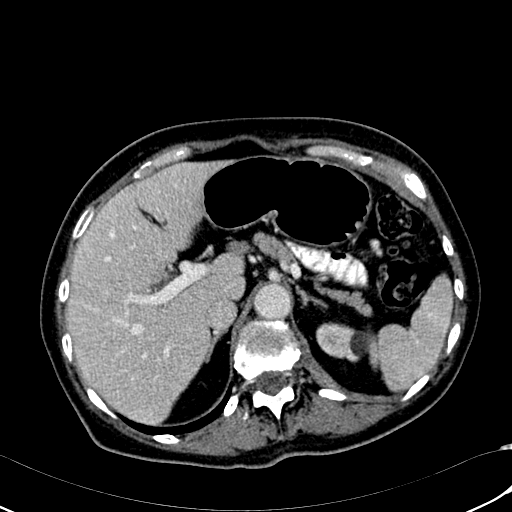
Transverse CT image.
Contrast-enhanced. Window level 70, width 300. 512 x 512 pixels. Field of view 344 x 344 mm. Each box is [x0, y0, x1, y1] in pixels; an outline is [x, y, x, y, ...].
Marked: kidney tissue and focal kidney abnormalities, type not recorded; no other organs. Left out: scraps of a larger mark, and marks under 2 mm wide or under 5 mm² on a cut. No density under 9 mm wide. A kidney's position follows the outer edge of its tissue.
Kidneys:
The right kidney is not seen on this cut. Left kidney tissue: outline [324, 324, 338, 324, 339, 326, 348, 327, 349, 329, 354, 330, 350, 341, 350, 348, 354, 354, 359, 358, 356, 362, 349, 361, 346, 357, 332, 356, 331, 354, 326, 353, 320, 347, 319, 342, 317, 341, 317, 330], at the level of its upper pole.
Abnormality of the left kidney, lateral part, 19 x 14 mm, at [349, 329, 371, 360]; attenuation near -10 HU, near water density, hypodense to the adjacent parenchyma (120 HU).